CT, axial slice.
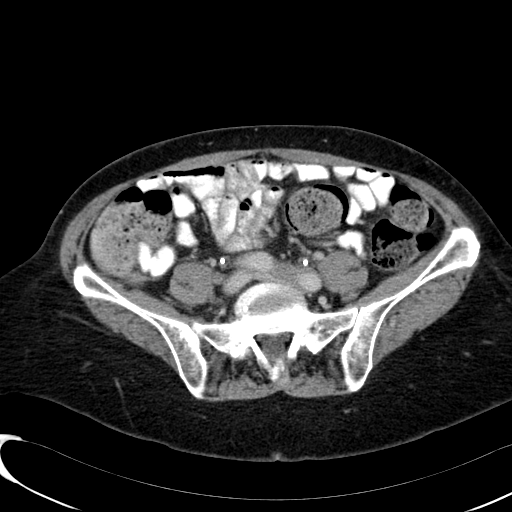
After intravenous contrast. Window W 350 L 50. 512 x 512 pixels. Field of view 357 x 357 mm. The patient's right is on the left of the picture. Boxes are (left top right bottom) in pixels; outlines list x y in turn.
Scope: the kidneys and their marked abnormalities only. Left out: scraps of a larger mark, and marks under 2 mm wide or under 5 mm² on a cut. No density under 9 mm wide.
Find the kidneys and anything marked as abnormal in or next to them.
This slice is about 6 cm below the level of the kidneys and shows no kidney.